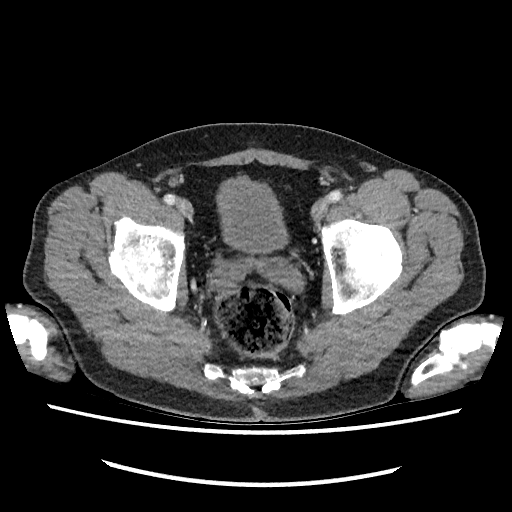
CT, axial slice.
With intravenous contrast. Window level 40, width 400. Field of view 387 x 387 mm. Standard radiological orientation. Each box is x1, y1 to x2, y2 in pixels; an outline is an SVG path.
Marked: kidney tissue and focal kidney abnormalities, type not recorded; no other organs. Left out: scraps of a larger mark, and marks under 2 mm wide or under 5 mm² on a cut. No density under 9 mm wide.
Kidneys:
The slice lies below the level of the kidney, by about 16 cm; no kidney tissue is cut.